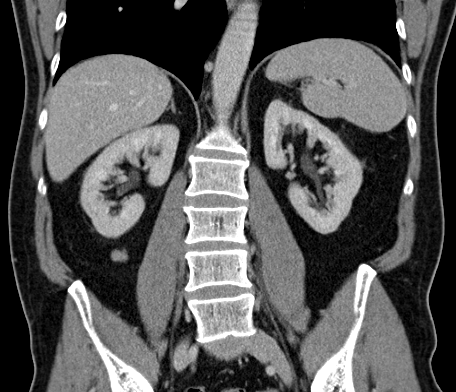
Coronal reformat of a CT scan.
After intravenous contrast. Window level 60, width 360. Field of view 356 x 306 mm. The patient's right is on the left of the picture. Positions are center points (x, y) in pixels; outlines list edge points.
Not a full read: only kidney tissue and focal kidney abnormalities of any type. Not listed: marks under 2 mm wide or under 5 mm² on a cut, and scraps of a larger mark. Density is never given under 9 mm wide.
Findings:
Right kidney tissue: outline (161, 125) (172, 125) (179, 131) (179, 142) (177, 146) (176, 155) (168, 177) (162, 184) (155, 185) (150, 183) (149, 175) (152, 166) (145, 161) (145, 156) (142, 153) (141, 153) (135, 160) (126, 160) (119, 163) (115, 171) (104, 183) (103, 194) (108, 201) (110, 213) (113, 216) (115, 216) (122, 209) (124, 202) (134, 194) (140, 194) (142, 196) (144, 200) (144, 210) (140, 218) (132, 228) (122, 236) (118, 238) (108, 238) (103, 236) (95, 228) (90, 217) (86, 213) (81, 204) (82, 183) (87, 171) (98, 156) (114, 141) (126, 135). Left kidney tissue: outline (274, 100) (281, 100) (286, 104) (318, 120) (331, 130) (351, 154) (360, 161) (360, 187) (353, 198) (353, 203) (349, 212) (336, 231) (331, 234) (324, 235) (313, 229) (298, 214) (292, 205) (290, 199) (290, 187) (292, 185) (298, 185) (309, 197) (310, 202) (318, 209) (324, 210) (327, 206) (331, 204) (333, 199) (333, 189) (336, 185) (336, 180) (333, 171) (327, 161) (329, 152) (322, 143) (310, 138) (309, 134) (305, 130) (296, 126) (288, 125) (282, 131) (282, 148) (287, 150) (286, 160) (278, 168) (273, 168) (268, 165) (264, 153) (264, 126) (268, 108).
No abnormality is recorded in either kidney on this cut.